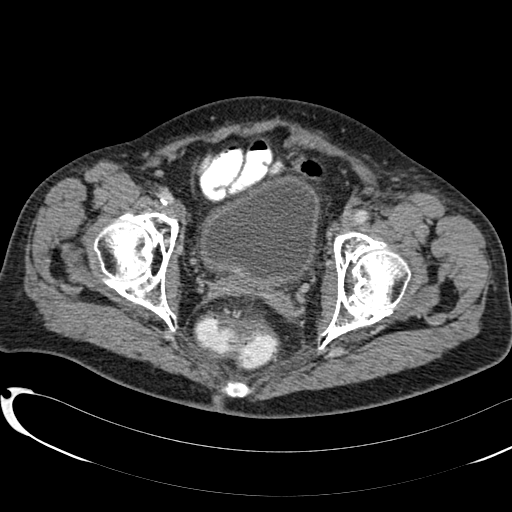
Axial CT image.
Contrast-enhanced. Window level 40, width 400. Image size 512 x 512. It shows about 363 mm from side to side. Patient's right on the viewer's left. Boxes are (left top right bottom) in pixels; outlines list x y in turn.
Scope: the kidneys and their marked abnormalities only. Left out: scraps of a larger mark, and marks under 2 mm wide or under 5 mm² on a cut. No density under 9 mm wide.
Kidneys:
The slice lies below the level of the kidneys, by roughly 12 cm; no kidney tissue is cut.